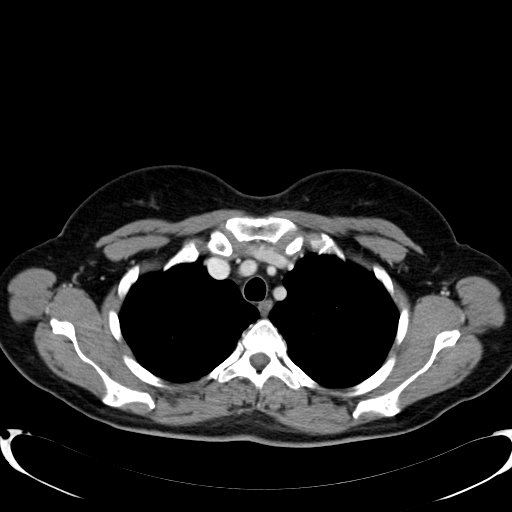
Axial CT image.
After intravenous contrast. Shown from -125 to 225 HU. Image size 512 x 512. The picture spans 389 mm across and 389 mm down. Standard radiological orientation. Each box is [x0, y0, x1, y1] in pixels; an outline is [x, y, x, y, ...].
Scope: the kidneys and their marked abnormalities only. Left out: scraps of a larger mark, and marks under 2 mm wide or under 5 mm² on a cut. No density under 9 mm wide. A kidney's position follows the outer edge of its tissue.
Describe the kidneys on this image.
No kidney is on this slice, which lies about 21 cm above the level of the kidneys.